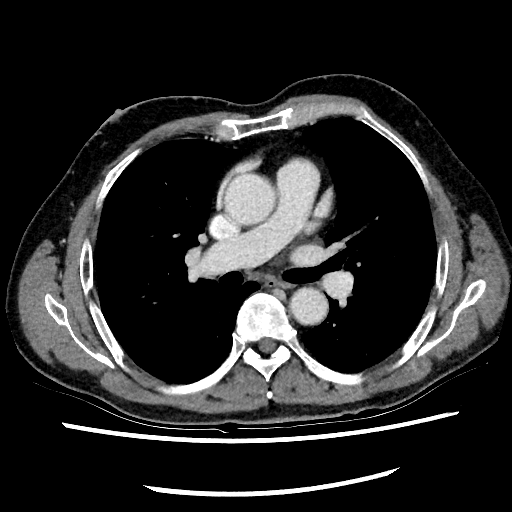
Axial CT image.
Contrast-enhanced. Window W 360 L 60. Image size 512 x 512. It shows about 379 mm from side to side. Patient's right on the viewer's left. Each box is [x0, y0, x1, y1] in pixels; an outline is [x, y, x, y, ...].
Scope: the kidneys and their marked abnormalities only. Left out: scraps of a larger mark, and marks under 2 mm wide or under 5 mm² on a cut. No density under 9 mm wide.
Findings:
The slice lies above the level of the kidneys, by roughly 16 cm; no kidney tissue is cut.